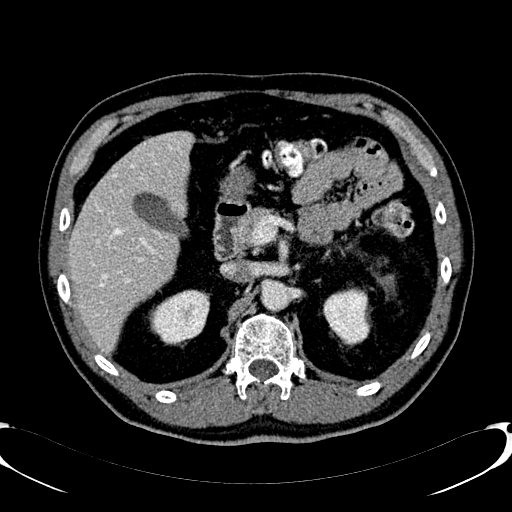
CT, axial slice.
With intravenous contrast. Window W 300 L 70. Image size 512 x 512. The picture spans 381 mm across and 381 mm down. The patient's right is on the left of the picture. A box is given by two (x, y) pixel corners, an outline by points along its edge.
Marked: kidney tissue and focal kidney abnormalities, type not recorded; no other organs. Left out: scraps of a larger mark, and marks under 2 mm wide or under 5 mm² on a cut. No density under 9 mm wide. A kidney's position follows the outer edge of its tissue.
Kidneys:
The right renal parenchyma is at (151, 290)-(211, 343), cut through its upper pole. The left renal parenchyma is at (322, 289)-(371, 345); the slice crosses its upper pole.
No focal abnormality is marked in the right kidney on this image.